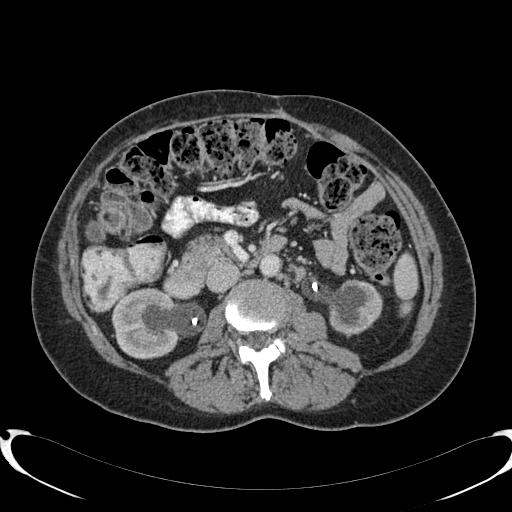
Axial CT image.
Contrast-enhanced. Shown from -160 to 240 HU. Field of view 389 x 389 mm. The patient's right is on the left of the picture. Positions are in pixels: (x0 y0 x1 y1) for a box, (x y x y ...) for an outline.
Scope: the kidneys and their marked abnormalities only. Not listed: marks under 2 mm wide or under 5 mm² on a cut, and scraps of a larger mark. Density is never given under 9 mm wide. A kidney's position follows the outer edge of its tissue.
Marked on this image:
The right renal parenchyma is at (110 287 180 360). Left kidney tissue: (328 278 384 338).
No abnormality is recorded in either kidney on this cut.